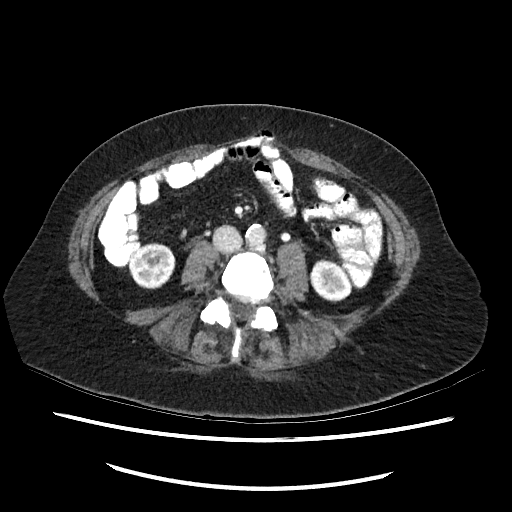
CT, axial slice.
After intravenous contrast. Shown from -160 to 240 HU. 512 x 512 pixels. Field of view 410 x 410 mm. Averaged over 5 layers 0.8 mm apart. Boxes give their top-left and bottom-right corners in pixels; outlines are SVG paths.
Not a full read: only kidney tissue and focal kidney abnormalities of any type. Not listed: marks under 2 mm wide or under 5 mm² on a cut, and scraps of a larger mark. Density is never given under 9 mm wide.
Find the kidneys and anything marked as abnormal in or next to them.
Right kidney tissue: outline M153 244L163 245L167 247L172 252L175 262L170 277L162 285L154 288H147L136 283L130 271V260L136 251L144 246Z, at the level of its lower pole. Left kidney tissue: outline M319 261H328L335 264L348 278L350 292L346 297L338 300H329L319 294L312 286L311 273L315 264Z, cut through its lower pole.
No focal abnormality is recorded in the left kidney on this cut.